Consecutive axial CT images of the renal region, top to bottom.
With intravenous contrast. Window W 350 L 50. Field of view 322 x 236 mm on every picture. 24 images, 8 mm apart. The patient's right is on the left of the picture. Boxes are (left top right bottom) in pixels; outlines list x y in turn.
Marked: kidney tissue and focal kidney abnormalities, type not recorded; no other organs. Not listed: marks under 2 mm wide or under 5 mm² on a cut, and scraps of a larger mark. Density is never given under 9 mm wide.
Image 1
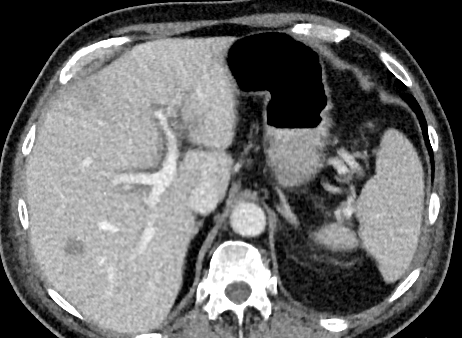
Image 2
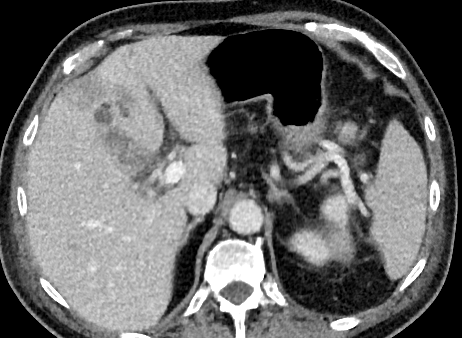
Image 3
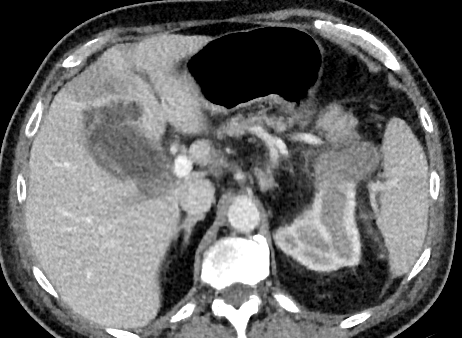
Left kidney: first seen on image 2. A focal abnormality on the left continues beyond image 3.
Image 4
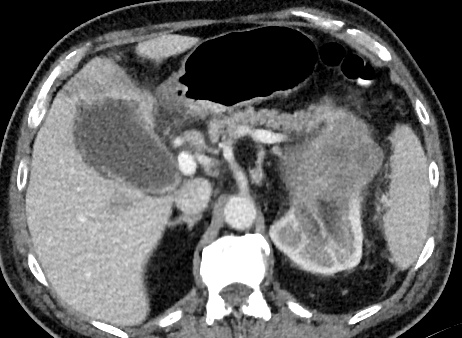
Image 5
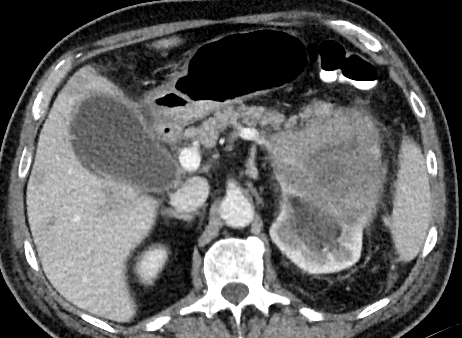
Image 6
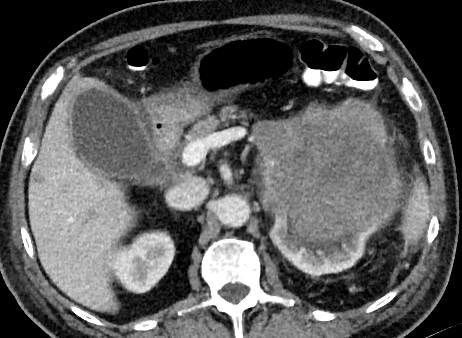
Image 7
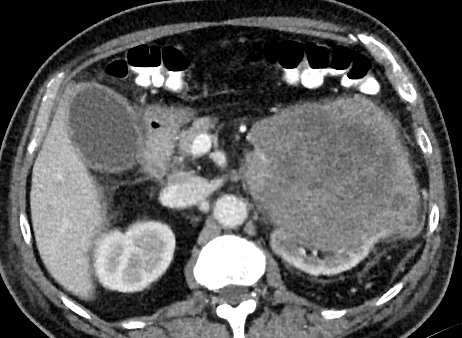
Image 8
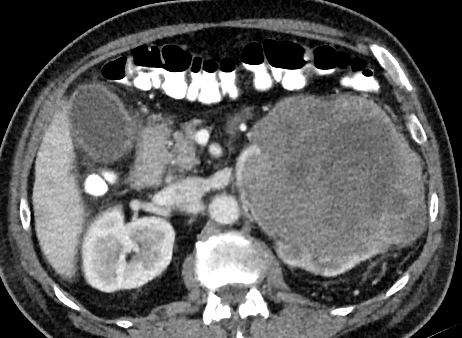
The right kidney comes into view on image 5. Image 5: right kidney (131 243 171 286) and left kidney outline (282 185 296 191 313 204 318 205 343 220 354 221 365 217 370 218 362 242 361 259 355 266 347 270 340 270 339 270 341 272 337 273 308 274 282 253 281 250 272 241 270 231 279 212 281 204 280 186). A focal abnormality on the left continues beyond image 8. The left kidney ends on image 8.
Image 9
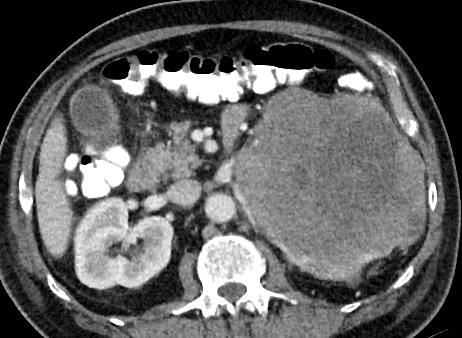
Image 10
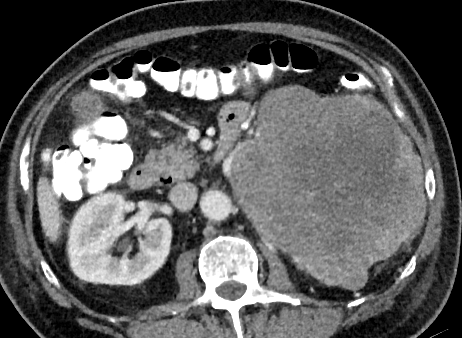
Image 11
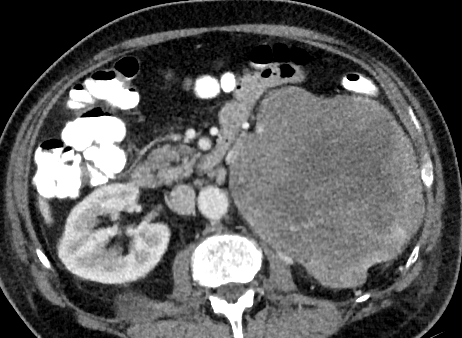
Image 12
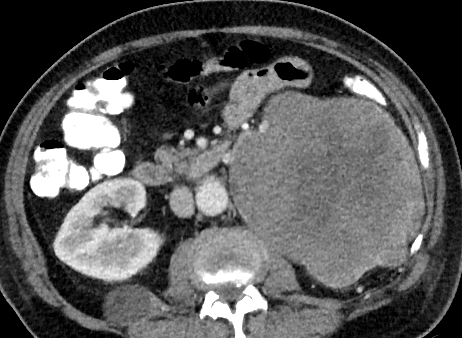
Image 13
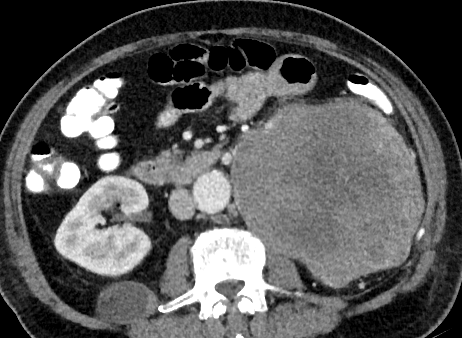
Image 10: right kidney (65 190 175 287). The left kidney shows a focal abnormality that goes on past image 13.
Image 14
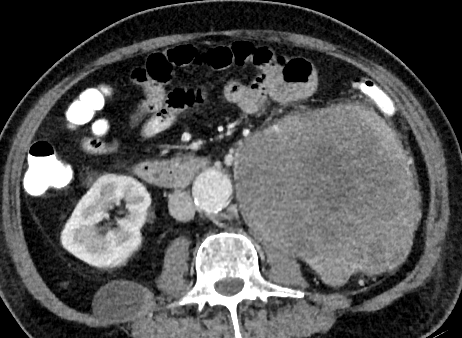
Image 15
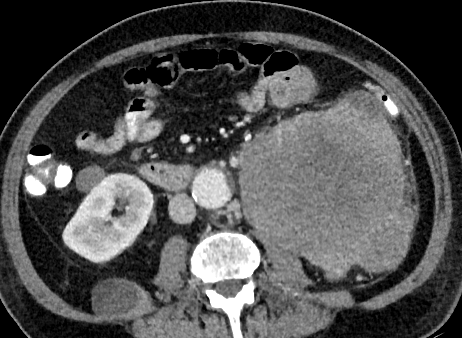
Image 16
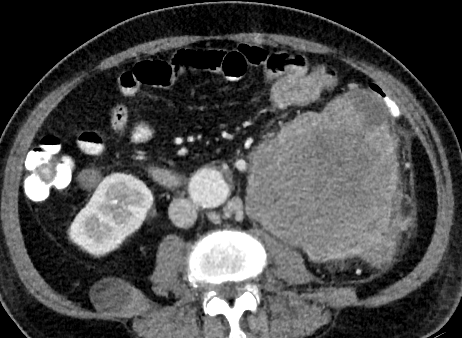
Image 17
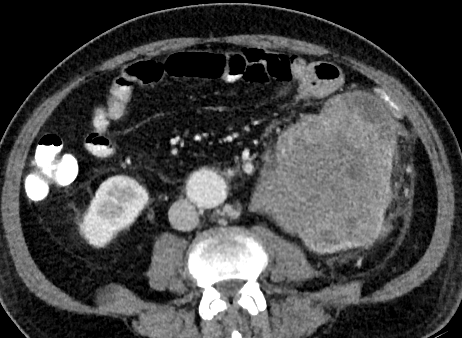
On image 15, right kidney outline (117 174 129 175 136 178 148 188 154 199 152 212 150 214 149 220 132 246 108 262 92 262 72 250 66 244 64 239 64 232 81 203 91 192 92 189 107 176). The right kidney has a focal abnormality of 2.2 x 1.8 cm, anterolateral lower pole, on images 14 to 16, widest on image 15 at (75 164 108 195); attenuation near 45 HU, lower than the kidney tissue beside it (about 165 HU). The left kidney shows a focal abnormality that goes on past image 17.
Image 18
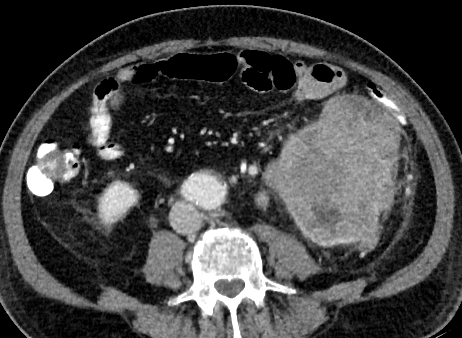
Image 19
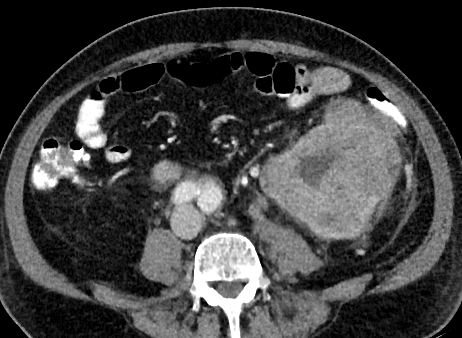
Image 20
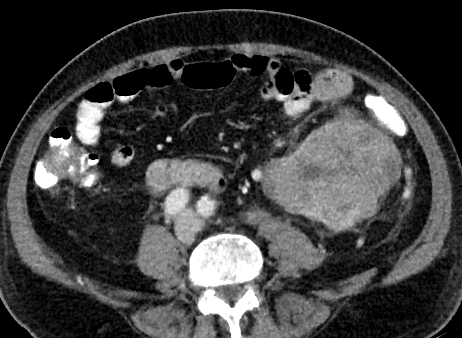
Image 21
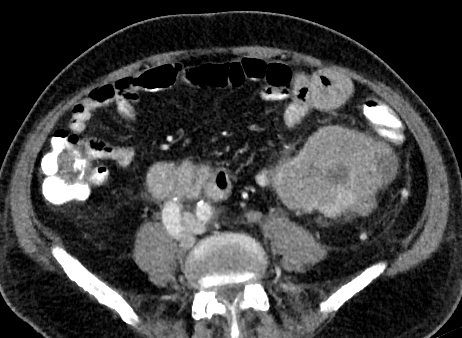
Image 18: right kidney (97 180 141 228). The left kidney shows a focal abnormality that goes on past image 21. The right kidney ends on image 18.
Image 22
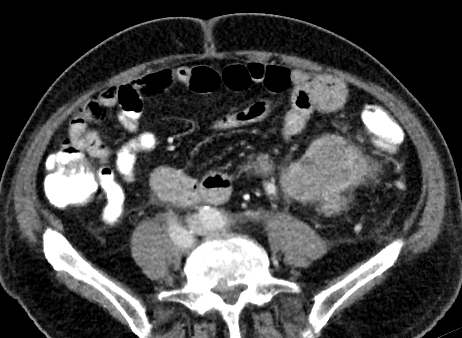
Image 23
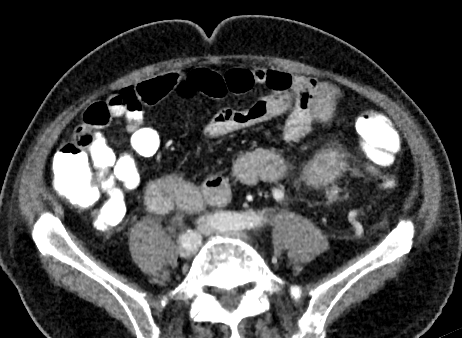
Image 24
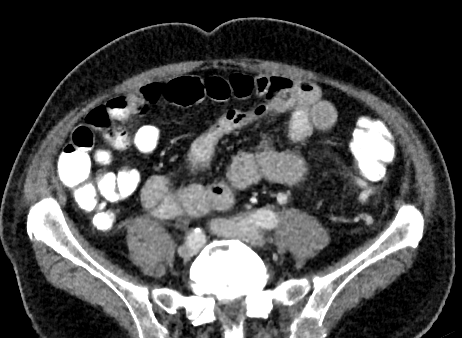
14.8 x 12.7 cm focal abnormality of the left kidney, seen from image 2 to 23; on image 11 it is at outline (286 87 299 87 312 95 322 97 366 97 377 101 391 114 398 123 418 164 421 175 423 198 425 203 425 215 423 215 423 221 420 223 418 230 412 240 395 260 373 266 369 270 364 282 355 288 337 289 326 287 305 267 298 265 289 258 282 256 276 252 269 245 262 241 250 227 233 193 229 174 229 161 235 145 246 133 248 134 257 126 259 111 266 98 274 91); attenuation near 50 HU.
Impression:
Right kidney: about 13 cm long, about 250 mL of kidney tissue, one marked focal abnormality seen on these images.
Left kidney: about 100 mL of kidney tissue, one marked focal abnormality.